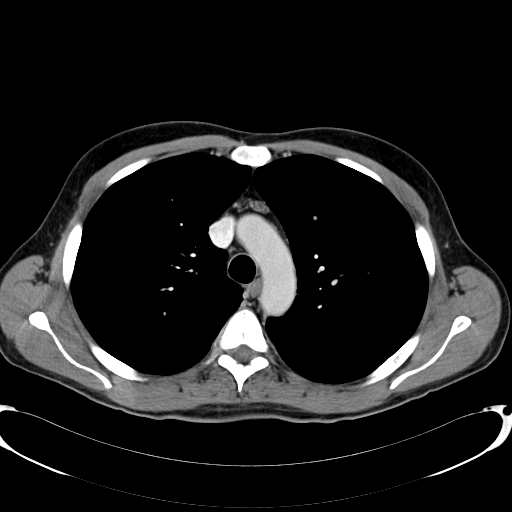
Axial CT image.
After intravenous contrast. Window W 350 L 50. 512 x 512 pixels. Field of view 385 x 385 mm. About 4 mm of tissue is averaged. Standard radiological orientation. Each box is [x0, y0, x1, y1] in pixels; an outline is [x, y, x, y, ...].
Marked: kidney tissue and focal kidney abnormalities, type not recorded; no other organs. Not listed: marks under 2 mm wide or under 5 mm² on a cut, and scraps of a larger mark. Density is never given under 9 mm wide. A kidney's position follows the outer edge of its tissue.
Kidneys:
This slice is roughly 22 cm above the level of the kidneys and shows no kidney.